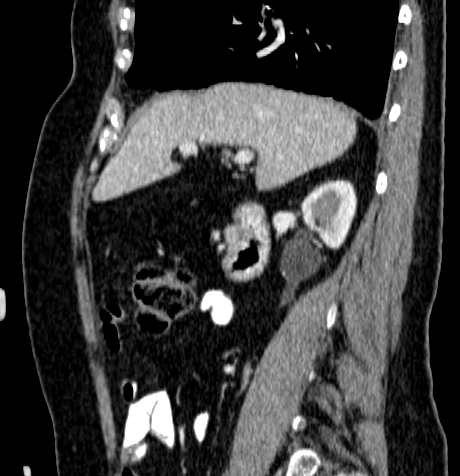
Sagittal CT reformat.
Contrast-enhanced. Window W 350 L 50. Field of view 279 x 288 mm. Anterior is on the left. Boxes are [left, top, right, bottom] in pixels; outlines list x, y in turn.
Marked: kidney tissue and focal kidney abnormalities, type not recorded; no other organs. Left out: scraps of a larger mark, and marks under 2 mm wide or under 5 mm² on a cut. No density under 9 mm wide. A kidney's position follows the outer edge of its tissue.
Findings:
Right kidney [300, 176, 357, 250].
No focal lesion is recorded in the right kidney on this cut.